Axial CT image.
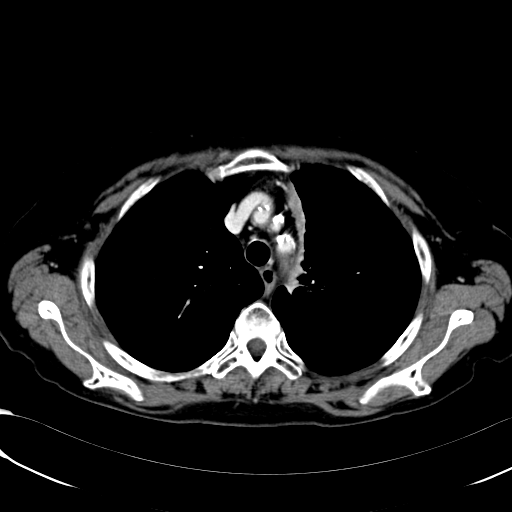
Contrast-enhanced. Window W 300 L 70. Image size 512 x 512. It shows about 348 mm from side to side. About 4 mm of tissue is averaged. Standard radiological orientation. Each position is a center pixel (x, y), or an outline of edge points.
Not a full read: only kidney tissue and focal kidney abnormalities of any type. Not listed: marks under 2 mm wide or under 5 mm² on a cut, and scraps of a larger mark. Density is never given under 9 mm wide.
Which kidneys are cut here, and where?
This slice is roughly 21 cm above the level of the kidneys and shows no kidney.
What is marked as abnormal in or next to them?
None.